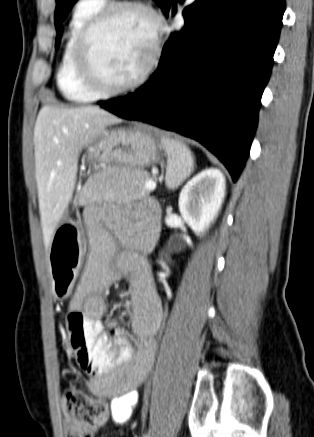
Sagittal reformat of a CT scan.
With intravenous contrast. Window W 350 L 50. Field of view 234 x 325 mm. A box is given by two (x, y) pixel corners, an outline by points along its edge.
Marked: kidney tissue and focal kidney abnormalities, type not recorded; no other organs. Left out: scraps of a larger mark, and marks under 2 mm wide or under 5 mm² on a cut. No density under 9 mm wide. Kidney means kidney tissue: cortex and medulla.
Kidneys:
The left renal parenchyma is at (177, 165)-(228, 237).
The left kidney shows no marked focal abnormality here.